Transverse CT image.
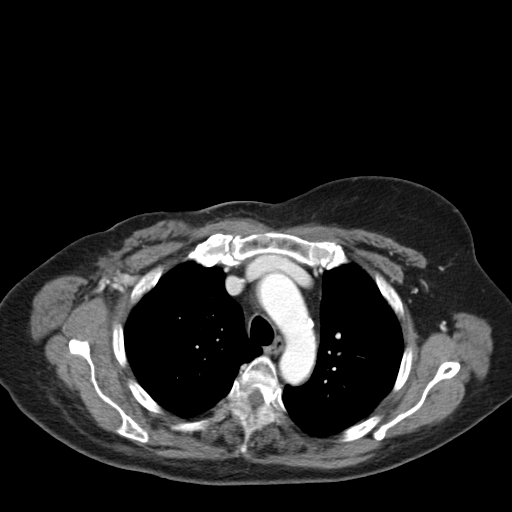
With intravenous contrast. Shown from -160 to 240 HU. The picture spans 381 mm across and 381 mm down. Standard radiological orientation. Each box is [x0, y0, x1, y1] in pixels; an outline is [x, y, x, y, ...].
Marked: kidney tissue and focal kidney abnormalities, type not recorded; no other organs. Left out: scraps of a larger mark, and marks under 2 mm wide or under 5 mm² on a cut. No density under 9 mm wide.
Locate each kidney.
The slice lies above the level of the kidneys, by roughly 15 cm; no kidney tissue is cut.
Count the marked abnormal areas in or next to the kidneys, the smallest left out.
None.